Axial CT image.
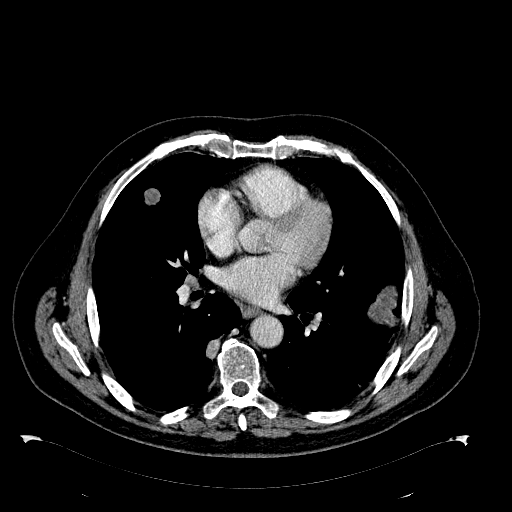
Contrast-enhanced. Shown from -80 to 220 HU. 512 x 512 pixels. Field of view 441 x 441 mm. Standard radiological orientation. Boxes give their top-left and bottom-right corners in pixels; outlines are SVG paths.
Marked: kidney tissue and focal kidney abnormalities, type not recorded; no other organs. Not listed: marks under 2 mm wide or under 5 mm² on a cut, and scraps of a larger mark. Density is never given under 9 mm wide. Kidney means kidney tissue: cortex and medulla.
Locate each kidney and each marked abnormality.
The slice lies above the level of the kidneys, by about 9 cm; no kidney tissue is cut.